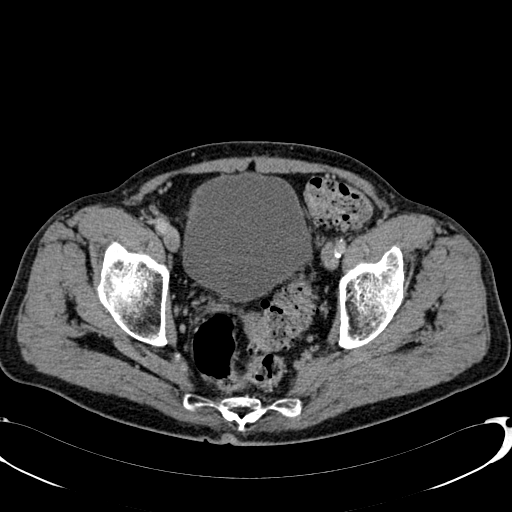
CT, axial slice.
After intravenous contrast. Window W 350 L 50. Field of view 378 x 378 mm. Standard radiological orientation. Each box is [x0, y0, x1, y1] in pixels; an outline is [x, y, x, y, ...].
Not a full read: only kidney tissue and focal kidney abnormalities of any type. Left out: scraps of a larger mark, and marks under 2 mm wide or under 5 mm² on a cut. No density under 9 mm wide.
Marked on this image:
This slice is roughly 11 cm below the level of the kidneys and shows no kidney.